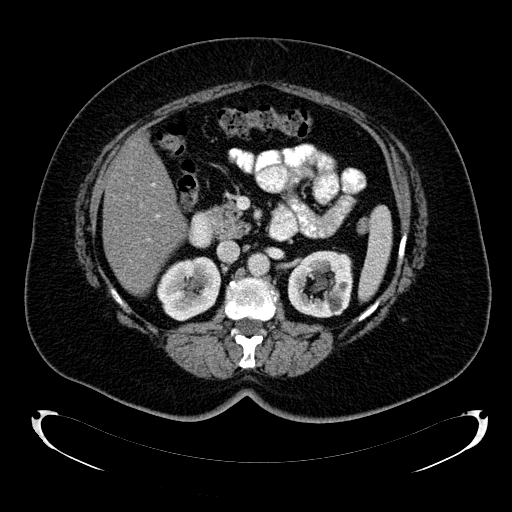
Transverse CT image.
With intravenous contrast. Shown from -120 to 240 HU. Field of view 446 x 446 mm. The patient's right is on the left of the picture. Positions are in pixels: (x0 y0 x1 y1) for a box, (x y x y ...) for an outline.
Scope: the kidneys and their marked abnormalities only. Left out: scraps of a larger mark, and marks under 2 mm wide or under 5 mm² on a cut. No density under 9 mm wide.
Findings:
Right kidney (155 255 222 323); the slice crosses its upper pole. Left kidney (286 249 354 319).
Lesion of the left kidney, posterolateral part, 16 x 14 mm, at (325 292 344 313); about 20 HU inside, darker than the nearby kidney tissue (about 145 HU).
The left kidney has a lesion of 9 x 9 mm, lateral part, at (337 280 349 292).
The right kidney shows no marked lesion here.